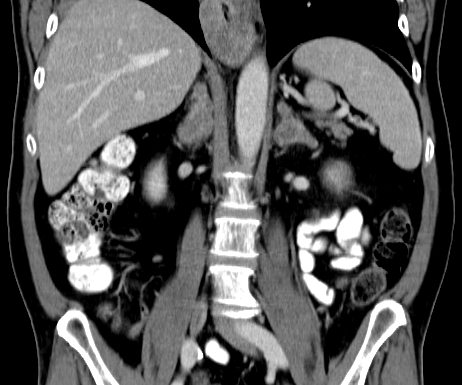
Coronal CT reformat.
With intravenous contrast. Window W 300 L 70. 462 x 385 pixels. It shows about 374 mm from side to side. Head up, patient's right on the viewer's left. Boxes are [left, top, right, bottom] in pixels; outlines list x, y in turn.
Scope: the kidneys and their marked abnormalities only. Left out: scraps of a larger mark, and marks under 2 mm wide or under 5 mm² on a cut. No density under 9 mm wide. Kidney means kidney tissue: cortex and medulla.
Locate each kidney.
Right kidney [144, 161, 167, 202]. Left kidney tissue: [320, 160, 355, 198].
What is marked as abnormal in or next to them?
No focal abnormality is marked in either kidney on this image.